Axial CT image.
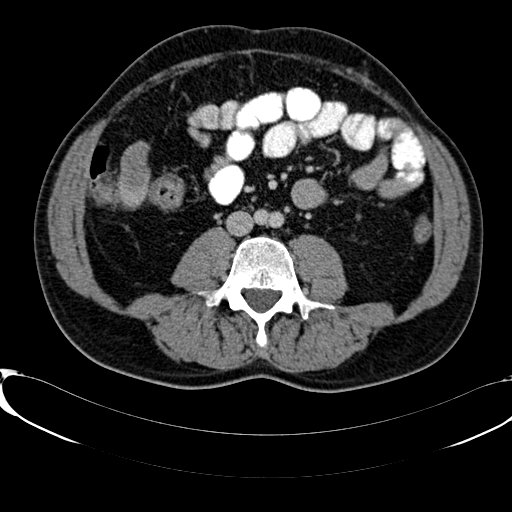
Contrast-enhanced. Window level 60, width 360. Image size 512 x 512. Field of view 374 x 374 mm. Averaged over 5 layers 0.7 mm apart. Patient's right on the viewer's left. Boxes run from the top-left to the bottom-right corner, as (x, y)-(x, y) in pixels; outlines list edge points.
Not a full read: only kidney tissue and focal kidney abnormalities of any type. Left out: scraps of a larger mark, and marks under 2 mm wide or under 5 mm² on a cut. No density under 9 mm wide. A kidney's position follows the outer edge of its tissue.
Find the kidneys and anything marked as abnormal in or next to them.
This slice is less than 3 cm below the level of the kidneys and shows no kidney.